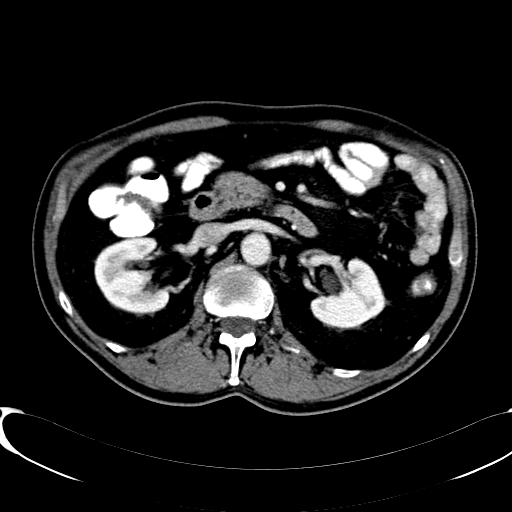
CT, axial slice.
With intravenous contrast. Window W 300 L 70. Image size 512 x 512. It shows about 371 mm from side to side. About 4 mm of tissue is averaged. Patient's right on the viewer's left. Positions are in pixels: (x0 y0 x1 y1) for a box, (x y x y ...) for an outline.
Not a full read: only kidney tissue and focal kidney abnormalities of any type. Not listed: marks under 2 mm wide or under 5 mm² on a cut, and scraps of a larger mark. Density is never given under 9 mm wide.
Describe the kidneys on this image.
The right renal parenchyma is at (92 236 170 315), at the level of its middle third. Left kidney (309 257 387 330), cut through its middle third.
No focal abnormality is marked in either kidney on this image.